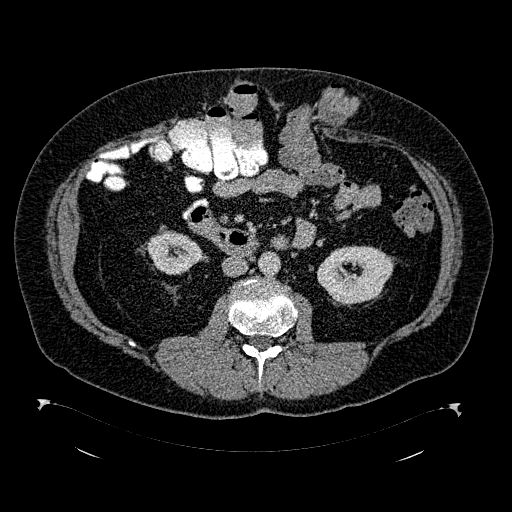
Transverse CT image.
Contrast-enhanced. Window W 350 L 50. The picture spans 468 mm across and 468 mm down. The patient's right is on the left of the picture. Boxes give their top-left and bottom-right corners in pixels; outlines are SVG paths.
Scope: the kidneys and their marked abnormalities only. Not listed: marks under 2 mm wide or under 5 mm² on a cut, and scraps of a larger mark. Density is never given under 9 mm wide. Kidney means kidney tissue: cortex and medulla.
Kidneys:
Right kidney tissue: outline M165 231H176L190 237L193 241H195L198 244L201 249V259L190 269L181 274H170L162 271L157 268L155 263L148 255L147 244L150 238Z; the slice crosses its lower pole. Left kidney tissue: outline M350 246H371L384 251L391 257L393 272L389 281L375 299L366 303L347 305L332 298L323 286L318 282V268L322 261L330 253L339 248Z.
No focal lesion is recorded in either kidney on this cut.